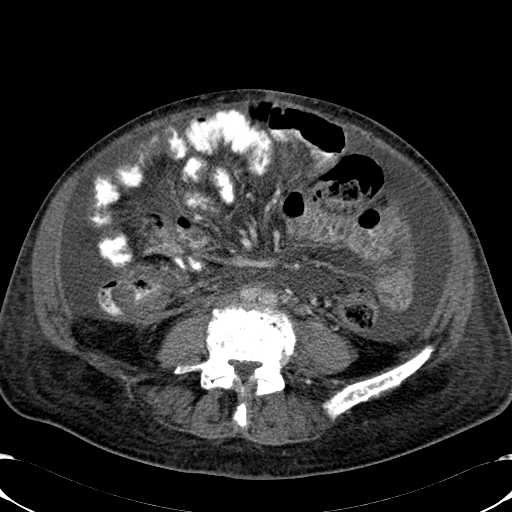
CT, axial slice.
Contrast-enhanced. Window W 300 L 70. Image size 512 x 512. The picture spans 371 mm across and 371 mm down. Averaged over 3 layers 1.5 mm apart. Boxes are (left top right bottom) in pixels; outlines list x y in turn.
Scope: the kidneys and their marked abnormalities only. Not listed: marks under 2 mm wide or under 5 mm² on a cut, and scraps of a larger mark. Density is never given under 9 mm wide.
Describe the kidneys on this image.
This slice is less than 3 cm below the level of the kidneys and shows no kidney.